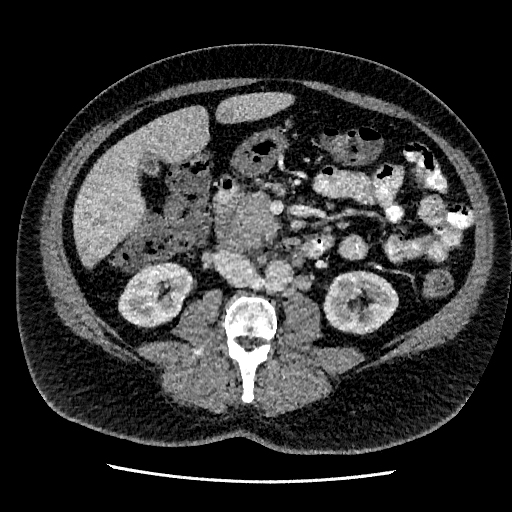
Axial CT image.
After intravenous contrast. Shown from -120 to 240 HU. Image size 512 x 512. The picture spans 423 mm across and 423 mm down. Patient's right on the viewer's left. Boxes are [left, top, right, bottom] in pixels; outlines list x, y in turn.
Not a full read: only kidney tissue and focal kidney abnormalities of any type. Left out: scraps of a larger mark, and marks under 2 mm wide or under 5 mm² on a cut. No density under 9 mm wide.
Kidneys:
Right kidney tissue: [117, 262, 195, 328]. Left kidney tissue: [322, 269, 401, 336].
No focal lesion is recorded in either kidney on this cut.